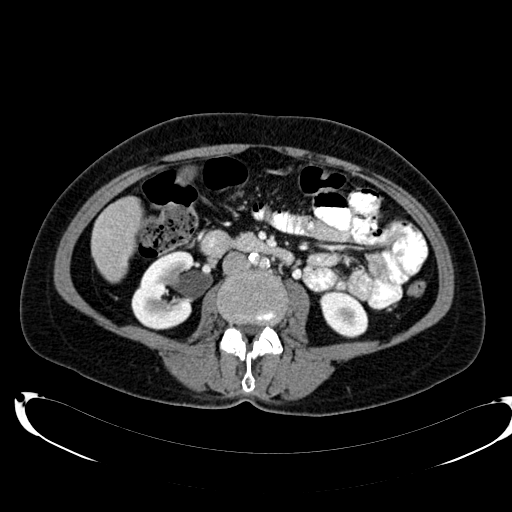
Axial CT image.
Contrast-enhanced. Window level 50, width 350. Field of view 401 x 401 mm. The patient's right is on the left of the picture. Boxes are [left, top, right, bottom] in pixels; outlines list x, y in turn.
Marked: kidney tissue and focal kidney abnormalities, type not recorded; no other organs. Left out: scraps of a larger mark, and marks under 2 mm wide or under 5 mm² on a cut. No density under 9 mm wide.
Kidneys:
Right kidney [130, 249, 195, 330]; the slice crosses its mid portion. Left kidney tissue: [320, 291, 369, 338]; the slice crosses its lower pole.
No focal abnormality is marked in either kidney on this image.